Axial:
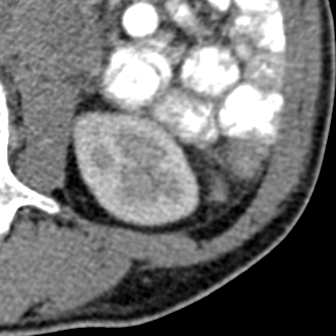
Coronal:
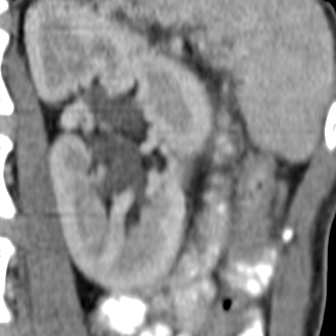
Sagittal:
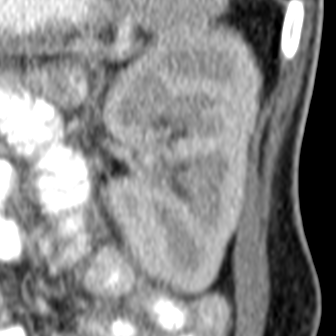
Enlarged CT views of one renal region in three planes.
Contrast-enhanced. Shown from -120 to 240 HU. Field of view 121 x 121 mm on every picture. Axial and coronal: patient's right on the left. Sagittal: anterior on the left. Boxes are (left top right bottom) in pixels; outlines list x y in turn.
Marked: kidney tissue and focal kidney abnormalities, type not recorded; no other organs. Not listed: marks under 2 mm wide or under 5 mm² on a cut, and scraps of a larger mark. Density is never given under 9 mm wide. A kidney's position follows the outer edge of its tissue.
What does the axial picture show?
The left renal parenchyma is at (73 112 199 228), at the level of its lower third.
No focal lesion is recorded in the left kidney on this cut.
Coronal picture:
Left kidney tissue: (22 0 212 299).
The left kidney shows no marked focal lesion here.
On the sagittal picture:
The left renal parenchyma is at (100 24 262 296).
No focal lesion is recorded in the left kidney on this cut.